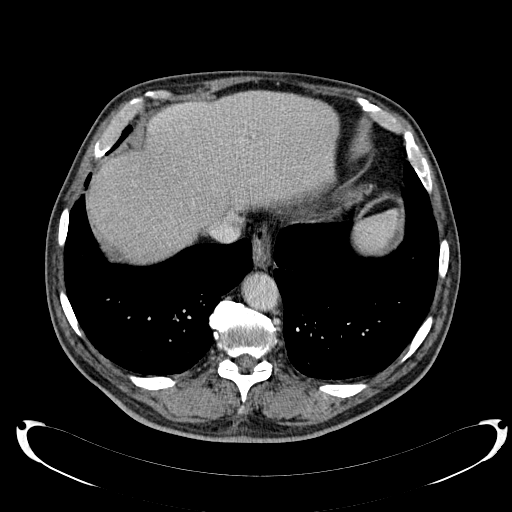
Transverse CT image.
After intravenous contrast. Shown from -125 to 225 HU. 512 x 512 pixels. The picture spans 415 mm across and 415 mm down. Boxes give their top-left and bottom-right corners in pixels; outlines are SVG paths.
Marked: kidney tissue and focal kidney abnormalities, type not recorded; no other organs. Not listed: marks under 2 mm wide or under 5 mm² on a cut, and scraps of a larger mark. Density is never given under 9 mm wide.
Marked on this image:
The slice lies above the level of the kidneys, by about 7 cm; no kidney tissue is cut.